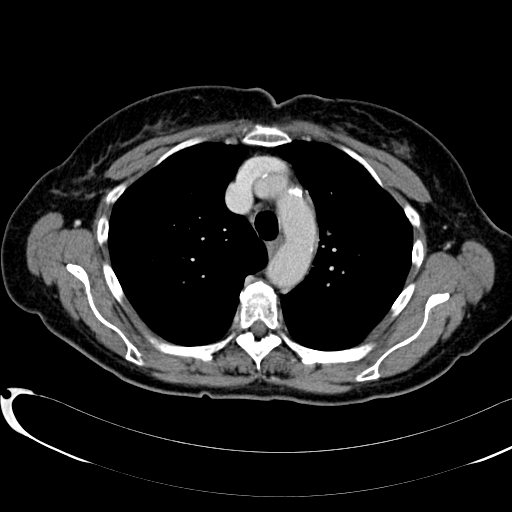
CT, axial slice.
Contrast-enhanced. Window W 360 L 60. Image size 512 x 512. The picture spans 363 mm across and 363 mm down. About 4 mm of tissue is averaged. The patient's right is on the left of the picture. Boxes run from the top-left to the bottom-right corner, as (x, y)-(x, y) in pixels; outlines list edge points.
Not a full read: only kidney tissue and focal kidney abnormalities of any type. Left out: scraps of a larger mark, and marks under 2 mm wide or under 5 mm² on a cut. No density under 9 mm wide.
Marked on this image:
No kidney is on this slice, which lies about 19 cm above the level of the kidneys.